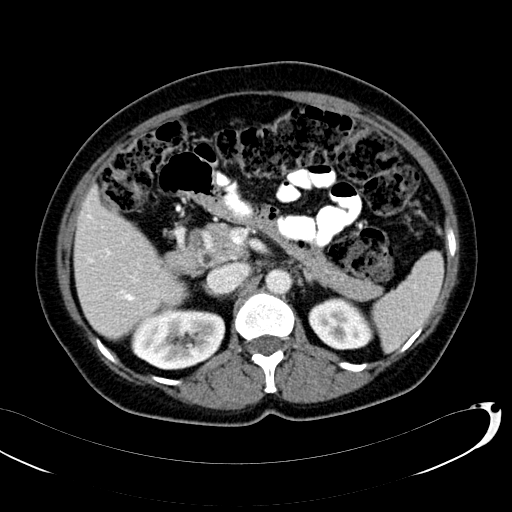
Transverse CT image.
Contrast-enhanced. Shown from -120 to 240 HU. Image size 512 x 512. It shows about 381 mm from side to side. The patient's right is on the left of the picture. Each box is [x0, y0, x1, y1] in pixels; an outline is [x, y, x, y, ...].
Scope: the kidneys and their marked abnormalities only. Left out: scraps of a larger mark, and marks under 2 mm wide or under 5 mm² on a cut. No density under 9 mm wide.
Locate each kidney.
Right kidney tissue: [131, 310, 227, 372], cut through its upper pole. The left renal parenchyma is at [307, 296, 374, 352]; the slice crosses its upper pole.
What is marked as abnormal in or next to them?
No focal lesion is recorded in either kidney on this cut.